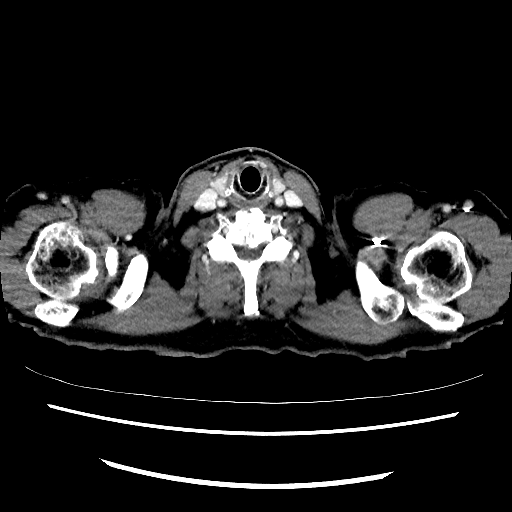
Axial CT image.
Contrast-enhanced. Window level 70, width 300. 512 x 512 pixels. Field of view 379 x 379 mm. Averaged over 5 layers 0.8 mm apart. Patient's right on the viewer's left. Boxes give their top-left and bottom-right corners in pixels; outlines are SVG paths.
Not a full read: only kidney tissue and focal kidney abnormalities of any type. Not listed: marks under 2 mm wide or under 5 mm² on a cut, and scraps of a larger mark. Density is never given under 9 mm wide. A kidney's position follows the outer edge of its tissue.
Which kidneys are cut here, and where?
The slice lies above the level of the kidneys, by about 31 cm; no kidney tissue is cut.
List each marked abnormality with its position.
None.